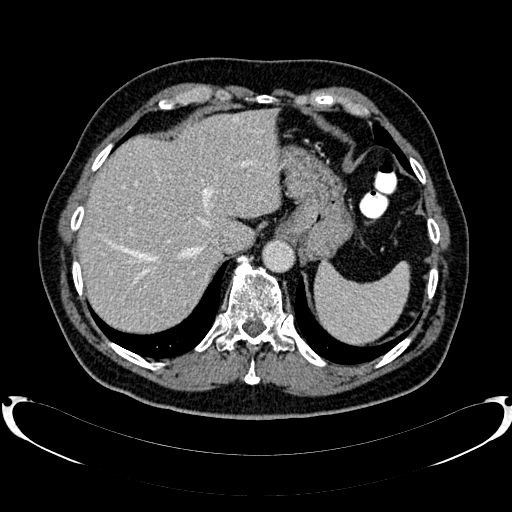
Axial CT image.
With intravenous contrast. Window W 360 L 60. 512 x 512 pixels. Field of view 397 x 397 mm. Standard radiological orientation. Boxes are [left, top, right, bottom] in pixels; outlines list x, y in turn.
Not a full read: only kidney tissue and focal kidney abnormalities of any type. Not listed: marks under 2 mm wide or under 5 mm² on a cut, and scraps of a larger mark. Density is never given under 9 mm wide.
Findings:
The slice lies above the level of the kidneys, by roughly 5 cm; no kidney tissue is cut.